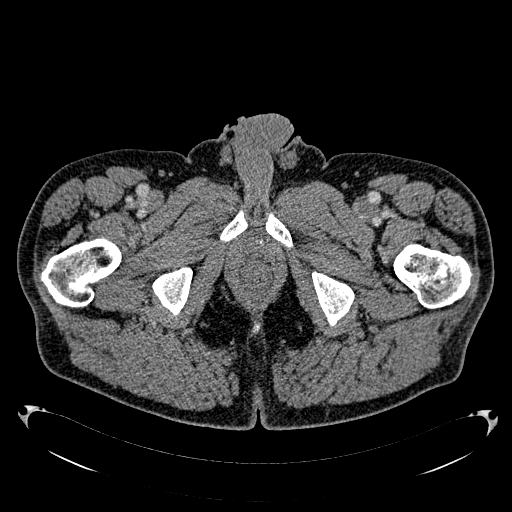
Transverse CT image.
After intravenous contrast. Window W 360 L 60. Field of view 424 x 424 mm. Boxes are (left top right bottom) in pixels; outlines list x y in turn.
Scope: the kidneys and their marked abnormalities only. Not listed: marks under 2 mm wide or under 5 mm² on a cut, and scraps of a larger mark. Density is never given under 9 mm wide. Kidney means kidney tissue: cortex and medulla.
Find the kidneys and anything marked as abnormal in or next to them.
No kidney is on this slice, which lies about 22 cm below the level of the kidney.